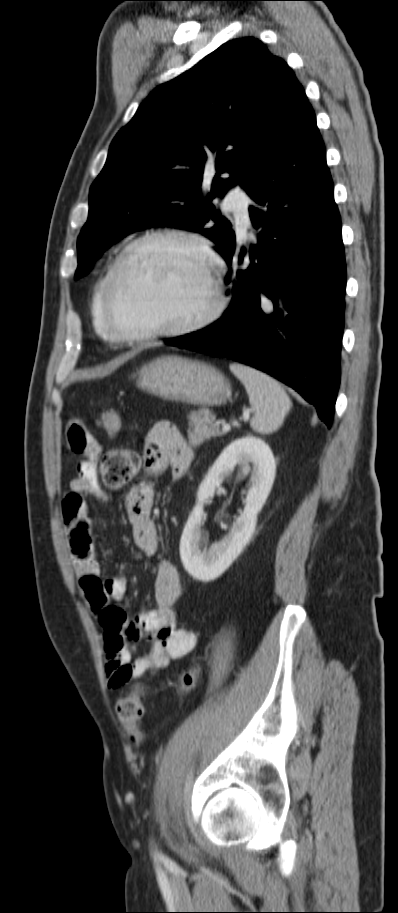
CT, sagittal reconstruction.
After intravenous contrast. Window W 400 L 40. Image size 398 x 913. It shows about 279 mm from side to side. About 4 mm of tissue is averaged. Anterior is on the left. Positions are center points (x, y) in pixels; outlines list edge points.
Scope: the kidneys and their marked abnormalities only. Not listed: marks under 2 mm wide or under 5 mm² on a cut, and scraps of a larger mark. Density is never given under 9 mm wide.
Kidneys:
Left kidney tissue: outline (247, 436) (262, 439) (269, 445) (276, 459) (276, 474) (274, 477) (273, 484) (269, 496) (258, 515) (256, 530) (249, 543) (229, 568) (219, 577) (211, 582) (200, 582) (193, 578) (186, 571) (180, 558) (180, 540) (182, 537) (183, 529) (196, 502) (197, 490) (210, 467) (222, 454) (222, 452) (229, 446) (230, 443) (236, 439) (240, 439).
No focal lesion is recorded in the left kidney on this cut.